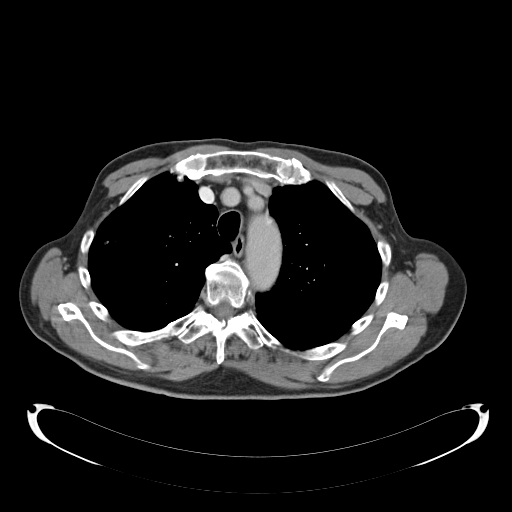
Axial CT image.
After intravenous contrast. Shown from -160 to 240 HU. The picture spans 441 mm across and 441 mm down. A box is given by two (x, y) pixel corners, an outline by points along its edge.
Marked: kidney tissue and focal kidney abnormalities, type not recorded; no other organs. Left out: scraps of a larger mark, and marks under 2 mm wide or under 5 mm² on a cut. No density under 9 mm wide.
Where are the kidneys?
No kidney is on this slice, which lies about 20 cm above the level of the kidneys.
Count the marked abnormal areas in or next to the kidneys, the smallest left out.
None.